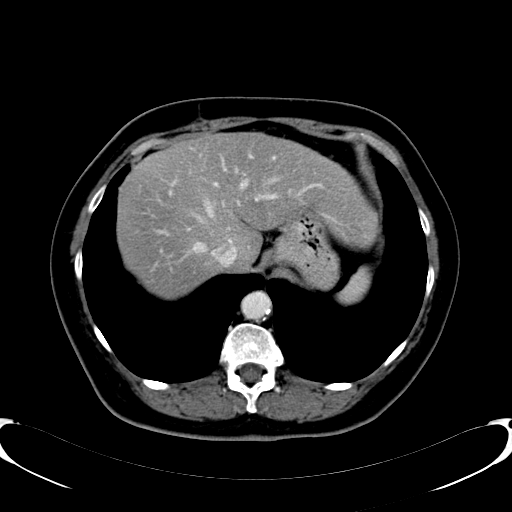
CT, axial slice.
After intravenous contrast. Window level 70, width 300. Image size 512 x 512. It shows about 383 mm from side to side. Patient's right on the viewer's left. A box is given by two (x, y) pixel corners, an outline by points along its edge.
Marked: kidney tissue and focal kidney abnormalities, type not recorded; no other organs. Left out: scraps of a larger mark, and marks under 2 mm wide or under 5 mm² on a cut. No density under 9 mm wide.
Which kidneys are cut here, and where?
This slice is about 3 cm above the level of the kidneys and shows no kidney.
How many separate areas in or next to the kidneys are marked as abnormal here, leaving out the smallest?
None.